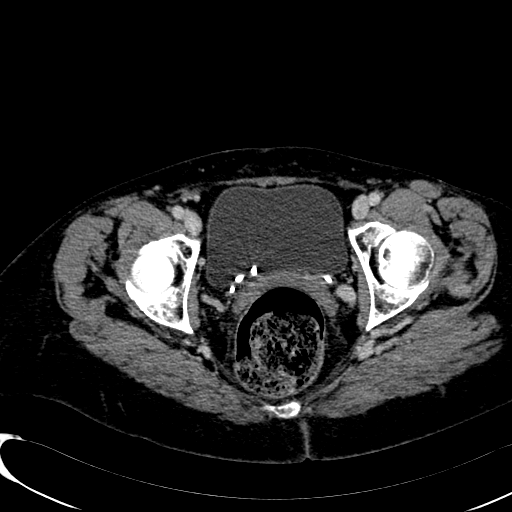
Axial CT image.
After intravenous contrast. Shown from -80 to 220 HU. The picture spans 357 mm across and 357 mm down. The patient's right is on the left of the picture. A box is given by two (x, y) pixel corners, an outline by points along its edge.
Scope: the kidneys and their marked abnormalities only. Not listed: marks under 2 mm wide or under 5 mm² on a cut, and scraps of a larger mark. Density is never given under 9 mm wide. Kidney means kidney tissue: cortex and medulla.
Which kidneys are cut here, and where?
No kidney is on this slice, which lies roughly 15 cm below the level of the kidneys.
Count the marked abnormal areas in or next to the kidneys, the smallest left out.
None.